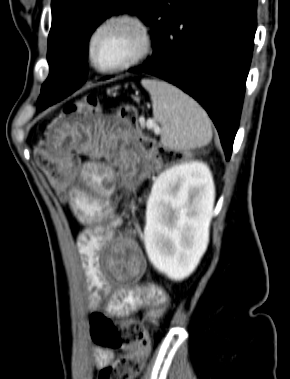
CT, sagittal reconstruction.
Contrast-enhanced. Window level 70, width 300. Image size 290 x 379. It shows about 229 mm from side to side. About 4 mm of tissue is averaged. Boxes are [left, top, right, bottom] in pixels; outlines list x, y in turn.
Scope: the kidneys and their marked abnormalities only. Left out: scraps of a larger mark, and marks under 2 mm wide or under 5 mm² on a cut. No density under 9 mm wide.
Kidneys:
Left kidney [143, 159, 217, 281].
The left kidney shows no marked abnormality here.